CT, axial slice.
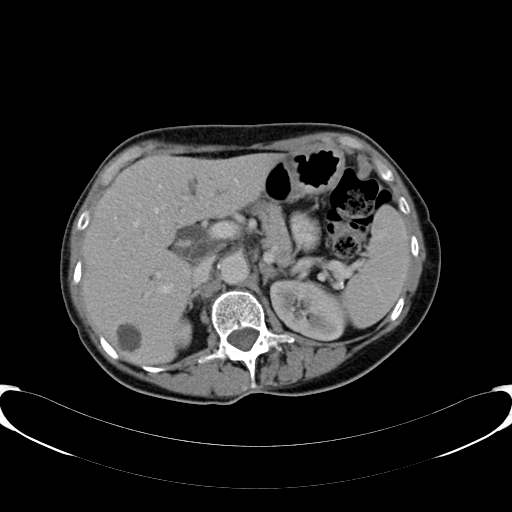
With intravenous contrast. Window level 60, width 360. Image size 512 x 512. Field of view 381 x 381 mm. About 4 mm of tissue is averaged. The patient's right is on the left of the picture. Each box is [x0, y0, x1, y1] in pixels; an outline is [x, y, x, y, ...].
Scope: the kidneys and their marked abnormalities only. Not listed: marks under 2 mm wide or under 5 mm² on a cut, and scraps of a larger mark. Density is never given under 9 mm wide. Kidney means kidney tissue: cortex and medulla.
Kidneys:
Right kidney [176, 317, 193, 350]; the slice crosses its upper pole. Left kidney [268, 278, 348, 343]; the slice crosses its upper pole.
No lesion is recorded in either kidney on this cut.